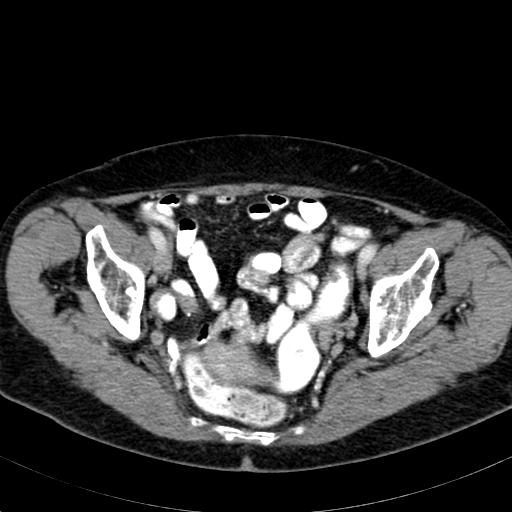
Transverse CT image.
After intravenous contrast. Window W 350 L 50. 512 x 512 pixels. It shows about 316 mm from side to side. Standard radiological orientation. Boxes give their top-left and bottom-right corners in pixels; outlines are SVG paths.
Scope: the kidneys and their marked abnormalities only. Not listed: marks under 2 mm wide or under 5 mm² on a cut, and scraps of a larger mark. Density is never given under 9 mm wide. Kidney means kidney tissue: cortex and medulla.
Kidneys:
No kidney is on this slice, which lies about 14 cm below the level of the kidneys.